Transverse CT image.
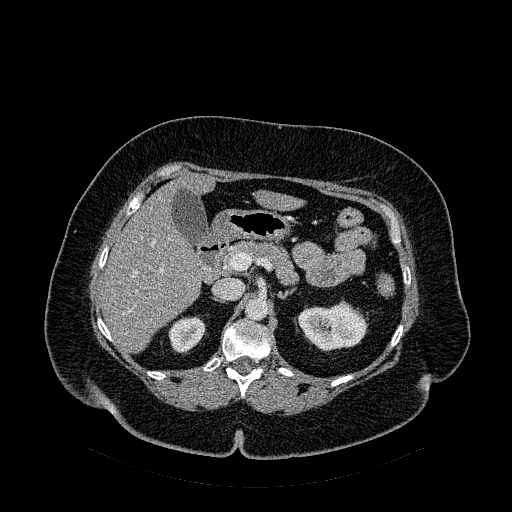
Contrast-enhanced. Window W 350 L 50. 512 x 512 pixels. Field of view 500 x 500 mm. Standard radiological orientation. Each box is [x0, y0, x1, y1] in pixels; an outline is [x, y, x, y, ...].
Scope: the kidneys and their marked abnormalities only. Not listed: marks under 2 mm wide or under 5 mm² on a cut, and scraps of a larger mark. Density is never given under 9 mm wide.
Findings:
Right kidney tissue: outline [195, 319, 199, 320, 203, 325, 204, 329, 203, 335, 199, 341, 190, 349, 184, 352, 177, 352, 174, 350, 170, 340, 171, 329, 179, 322, 185, 320, 194, 320], cut through its upper pole. Left kidney tissue: outline [338, 305, 346, 306, 350, 309, 352, 313, 363, 319, 365, 324, 365, 334, 357, 343, 349, 347, 336, 348, 334, 350, 324, 350, 318, 347, 307, 338, 298, 323, 298, 317, 305, 310, 313, 308, 330, 309], at the level of its upper pole.
No focal abnormality is recorded in either kidney on this cut.